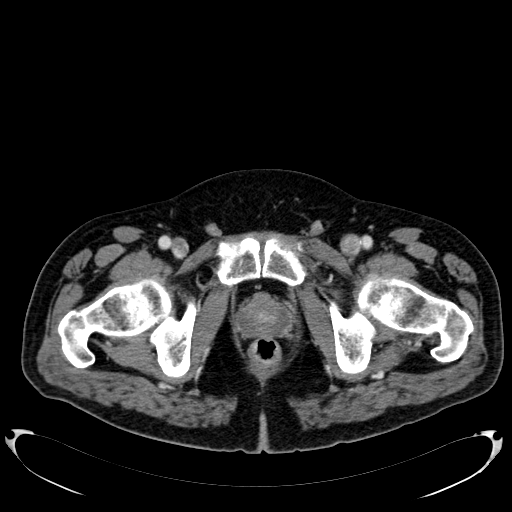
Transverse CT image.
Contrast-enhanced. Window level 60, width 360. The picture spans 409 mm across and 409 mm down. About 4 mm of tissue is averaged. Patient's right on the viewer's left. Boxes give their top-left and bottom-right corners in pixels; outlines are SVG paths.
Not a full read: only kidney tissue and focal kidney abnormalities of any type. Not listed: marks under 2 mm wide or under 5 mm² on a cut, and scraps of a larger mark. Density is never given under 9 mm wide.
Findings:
The slice lies below the level of the kidneys, by about 21 cm; no kidney tissue is cut.